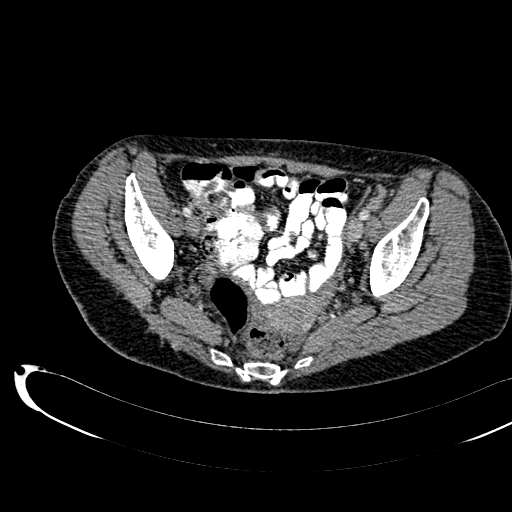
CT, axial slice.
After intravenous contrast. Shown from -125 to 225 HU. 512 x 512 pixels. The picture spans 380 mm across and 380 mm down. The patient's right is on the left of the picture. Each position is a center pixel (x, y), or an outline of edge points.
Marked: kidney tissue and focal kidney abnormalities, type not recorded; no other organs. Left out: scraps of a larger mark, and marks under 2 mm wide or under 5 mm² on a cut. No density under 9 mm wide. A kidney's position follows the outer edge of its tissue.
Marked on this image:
This slice is about 15 cm below the level of the kidneys and shows no kidney.